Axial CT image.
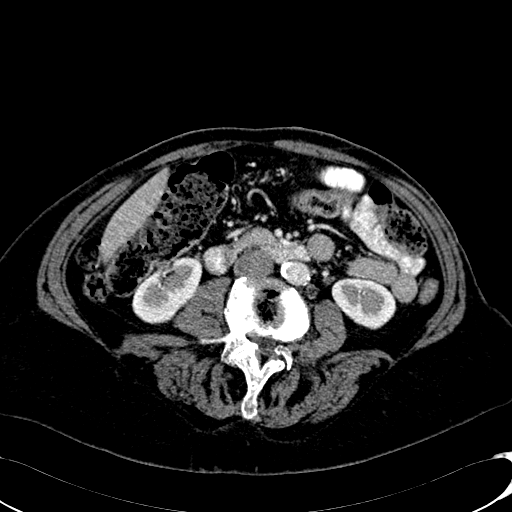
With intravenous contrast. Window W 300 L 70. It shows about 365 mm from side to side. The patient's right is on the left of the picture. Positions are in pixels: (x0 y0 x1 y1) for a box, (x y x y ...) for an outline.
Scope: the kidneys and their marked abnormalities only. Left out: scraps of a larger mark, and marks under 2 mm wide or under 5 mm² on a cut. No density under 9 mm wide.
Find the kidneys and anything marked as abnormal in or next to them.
Right kidney tissue: (131 256 203 325), at the level of its lower pole. Left kidney (330 277 398 330), cut through its lower pole.
No lesion is recorded in the left kidney on this cut.